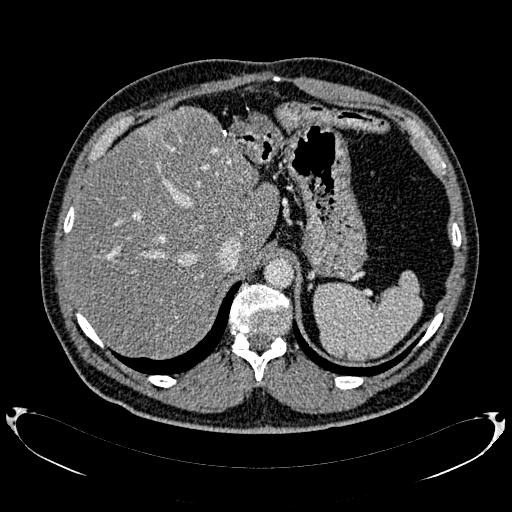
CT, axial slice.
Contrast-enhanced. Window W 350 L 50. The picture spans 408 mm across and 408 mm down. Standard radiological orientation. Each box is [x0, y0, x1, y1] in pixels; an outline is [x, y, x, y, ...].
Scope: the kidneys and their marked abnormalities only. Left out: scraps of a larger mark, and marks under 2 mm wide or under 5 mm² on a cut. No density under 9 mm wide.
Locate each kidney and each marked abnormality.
No kidney is on this slice, which lies about 5 cm above the level of the kidneys.